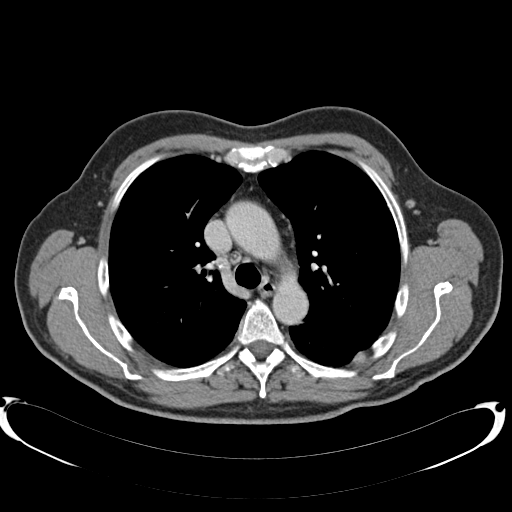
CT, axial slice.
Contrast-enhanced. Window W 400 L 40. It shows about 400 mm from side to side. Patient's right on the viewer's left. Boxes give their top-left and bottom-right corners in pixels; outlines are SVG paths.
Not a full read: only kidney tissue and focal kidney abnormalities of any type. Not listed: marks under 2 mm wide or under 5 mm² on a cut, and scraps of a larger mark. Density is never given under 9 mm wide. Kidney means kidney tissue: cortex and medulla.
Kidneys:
The slice lies above the level of the kidneys, by about 16 cm; no kidney tissue is cut.